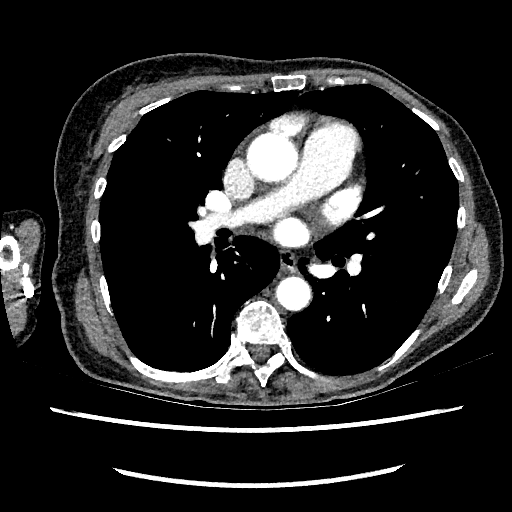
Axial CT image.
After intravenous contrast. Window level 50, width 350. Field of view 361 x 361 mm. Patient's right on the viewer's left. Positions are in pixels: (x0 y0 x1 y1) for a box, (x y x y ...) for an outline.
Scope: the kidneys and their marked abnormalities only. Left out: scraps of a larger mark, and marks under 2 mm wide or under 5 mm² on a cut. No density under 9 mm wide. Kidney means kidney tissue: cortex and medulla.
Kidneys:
The slice lies above the level of the kidneys, by roughly 9 cm; no kidney tissue is cut.